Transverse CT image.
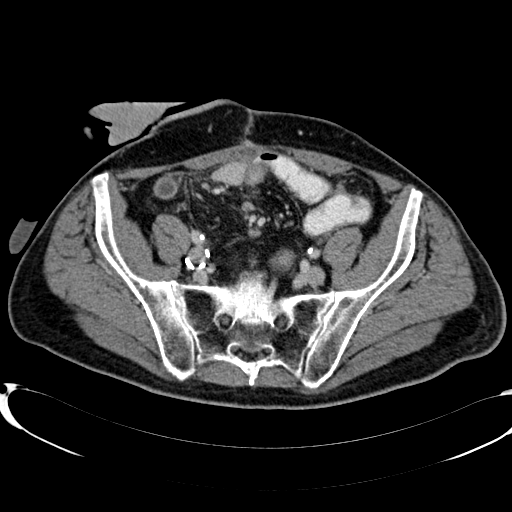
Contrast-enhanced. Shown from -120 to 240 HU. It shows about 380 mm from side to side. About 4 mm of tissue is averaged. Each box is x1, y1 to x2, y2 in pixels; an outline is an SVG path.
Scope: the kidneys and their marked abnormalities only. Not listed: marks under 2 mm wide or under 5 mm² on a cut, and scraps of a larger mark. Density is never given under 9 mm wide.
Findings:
The slice lies below the level of the kidney, by roughly 6 cm; no kidney tissue is cut.